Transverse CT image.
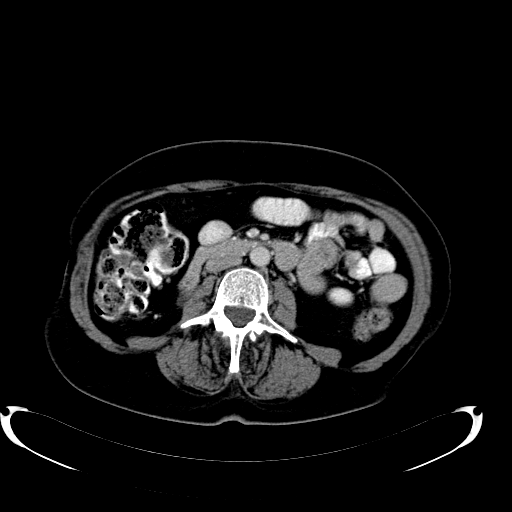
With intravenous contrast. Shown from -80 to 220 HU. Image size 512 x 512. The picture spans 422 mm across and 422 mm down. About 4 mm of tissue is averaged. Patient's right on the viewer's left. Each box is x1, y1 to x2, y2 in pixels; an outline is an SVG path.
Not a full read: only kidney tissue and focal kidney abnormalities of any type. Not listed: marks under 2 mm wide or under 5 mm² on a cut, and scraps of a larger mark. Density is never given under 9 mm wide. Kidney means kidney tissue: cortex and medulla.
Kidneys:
The right kidney is not seen on this cut. Left kidney tissue: x1=326 y1=286 x2=355 y2=308; the slice crosses its lower third.
The left kidney shows no marked abnormality here.